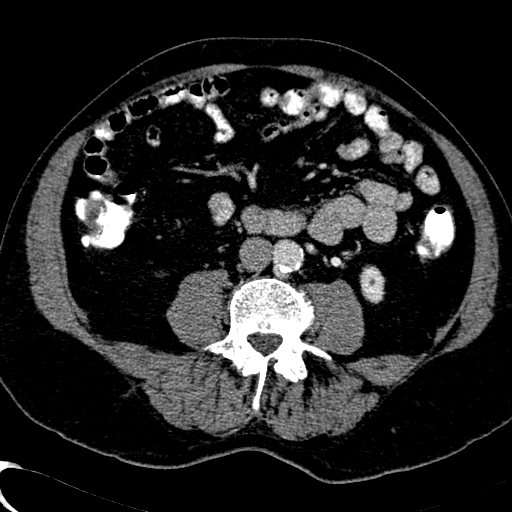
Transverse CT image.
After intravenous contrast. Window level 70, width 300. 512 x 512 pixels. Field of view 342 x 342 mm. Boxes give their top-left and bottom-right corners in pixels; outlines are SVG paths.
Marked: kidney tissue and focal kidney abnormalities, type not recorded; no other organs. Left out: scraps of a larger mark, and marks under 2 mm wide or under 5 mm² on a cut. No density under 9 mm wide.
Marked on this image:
This cut lies at the very end of the right kidney. Left kidney tissue: x1=359 y1=263 x2=387 y2=304, at the level of its lower pole.
- The left kidney has a lesion of 5 by 5 mm, at x1=369 y1=278 x2=377 y2=287.